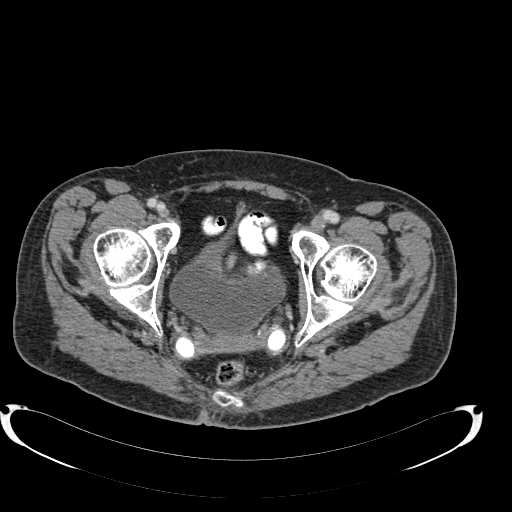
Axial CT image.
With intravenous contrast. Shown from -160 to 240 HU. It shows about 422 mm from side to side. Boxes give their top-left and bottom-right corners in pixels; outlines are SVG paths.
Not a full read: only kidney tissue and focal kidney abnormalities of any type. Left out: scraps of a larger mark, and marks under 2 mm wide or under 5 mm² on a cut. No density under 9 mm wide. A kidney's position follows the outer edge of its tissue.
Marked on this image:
The slice lies below the level of the kidneys, by about 18 cm; no kidney tissue is cut.